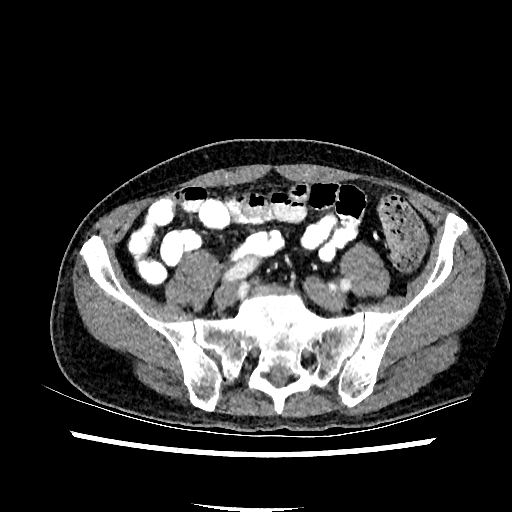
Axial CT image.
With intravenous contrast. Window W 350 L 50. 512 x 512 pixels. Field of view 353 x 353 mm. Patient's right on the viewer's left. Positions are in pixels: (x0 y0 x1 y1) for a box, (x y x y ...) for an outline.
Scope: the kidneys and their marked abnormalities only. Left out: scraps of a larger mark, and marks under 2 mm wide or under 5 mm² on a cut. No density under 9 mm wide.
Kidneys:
This slice is about 9 cm below the level of the kidneys and shows no kidney.